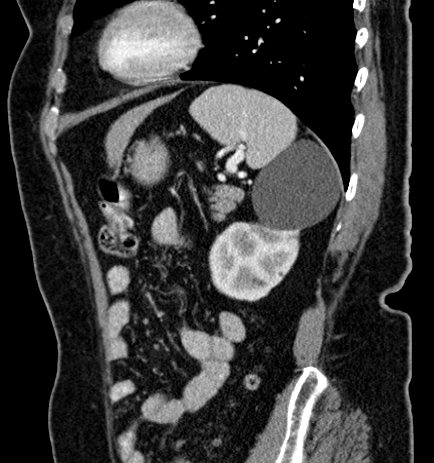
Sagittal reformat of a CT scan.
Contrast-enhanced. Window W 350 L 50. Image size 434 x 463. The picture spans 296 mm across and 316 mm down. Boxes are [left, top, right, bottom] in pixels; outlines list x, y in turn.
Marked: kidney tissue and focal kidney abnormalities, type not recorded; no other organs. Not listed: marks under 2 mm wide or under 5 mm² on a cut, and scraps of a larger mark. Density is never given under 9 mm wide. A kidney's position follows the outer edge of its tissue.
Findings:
Left kidney tissue: outline [239, 221, 250, 221, 252, 223, 265, 222, 274, 229, 282, 231, 292, 231, 301, 229, 301, 233, 299, 235, 298, 255, 289, 272, 286, 275, 281, 272, 279, 274, 283, 276, 282, 281, 265, 296, 253, 302, 234, 299, 223, 294, 214, 284, 210, 268, 210, 252, 215, 241, 232, 224].
[{"finding": "focal abnormality", "kidney": "left", "size": "6.6 x 5.7 cm", "density": "mean about 5 HU, close to water in density, darker than the nearby kidney tissue (about 85 HU)", "location": "outline [302, 139, 311, 140, 316, 143, 325, 152, 335, 167, 340, 182, 338, 202, 327, 217, 316, 224, 295, 231, 275, 230, 264, 223, 259, 218, 255, 210, 252, 203, 252, 193, 254, 185, 262, 169, 272, 159, 290, 143]"},
{"finding": "focal abnormality", "kidney": "left", "size": "1.0 x 0.6 cm", "location": "[251, 276, 267, 288]"},
{"finding": "focal abnormality", "kidney": "left", "notes": "smaller than 5 mm in this plane", "location": "[277, 270, 285, 277]"}]